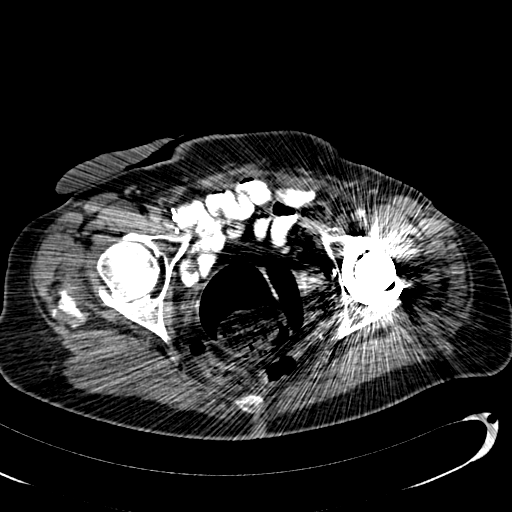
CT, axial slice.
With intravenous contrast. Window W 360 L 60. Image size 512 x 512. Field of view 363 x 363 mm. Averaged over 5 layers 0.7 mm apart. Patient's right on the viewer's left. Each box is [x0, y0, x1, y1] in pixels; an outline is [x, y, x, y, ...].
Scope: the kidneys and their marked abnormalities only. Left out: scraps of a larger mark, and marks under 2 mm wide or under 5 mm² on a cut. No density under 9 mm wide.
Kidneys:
No kidney is on this slice, which lies about 12 cm below the level of the kidneys.